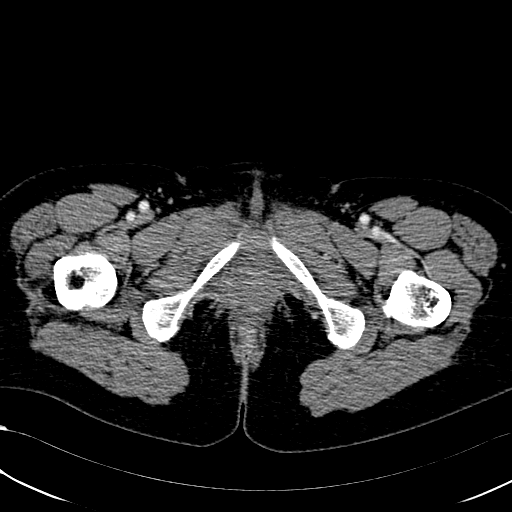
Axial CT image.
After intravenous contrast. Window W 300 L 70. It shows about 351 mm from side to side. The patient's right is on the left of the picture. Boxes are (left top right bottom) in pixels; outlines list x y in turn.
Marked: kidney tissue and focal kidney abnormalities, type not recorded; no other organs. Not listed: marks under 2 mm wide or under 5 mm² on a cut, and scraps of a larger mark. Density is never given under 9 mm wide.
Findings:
The slice lies below the level of the kidneys, by about 22 cm; no kidney tissue is cut.